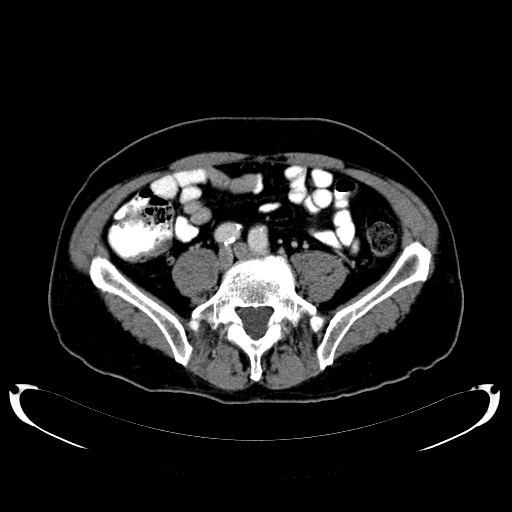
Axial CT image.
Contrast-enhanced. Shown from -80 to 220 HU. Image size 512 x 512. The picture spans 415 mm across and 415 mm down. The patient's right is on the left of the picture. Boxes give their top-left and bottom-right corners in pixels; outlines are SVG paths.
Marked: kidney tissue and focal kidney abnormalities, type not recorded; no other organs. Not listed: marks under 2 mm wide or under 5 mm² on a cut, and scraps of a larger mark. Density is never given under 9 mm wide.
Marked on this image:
The slice lies below the level of the kidneys, by roughly 5 cm; no kidney tissue is cut.